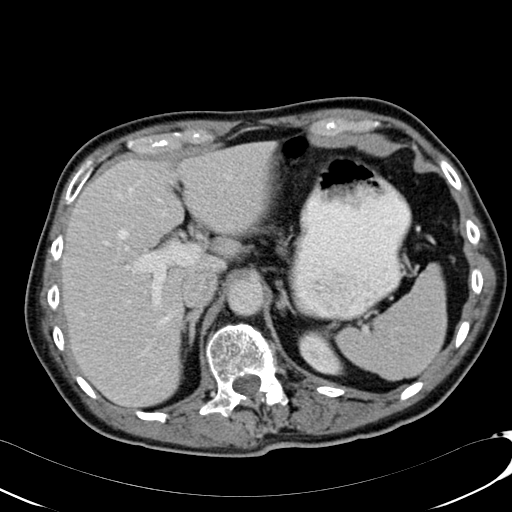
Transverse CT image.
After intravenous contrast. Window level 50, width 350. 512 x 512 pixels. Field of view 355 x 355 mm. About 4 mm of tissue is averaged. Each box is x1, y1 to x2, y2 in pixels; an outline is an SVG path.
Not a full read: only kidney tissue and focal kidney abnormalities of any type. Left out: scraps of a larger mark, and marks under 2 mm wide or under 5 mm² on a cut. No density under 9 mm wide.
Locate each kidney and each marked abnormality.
The right kidney is not seen on this cut. Left kidney x1=299 y1=331 x2=344 y2=376, at the level of its upper pole.
The left kidney shows no marked lesion here.